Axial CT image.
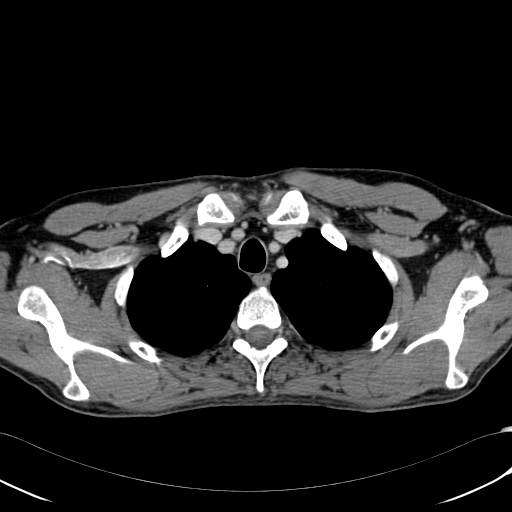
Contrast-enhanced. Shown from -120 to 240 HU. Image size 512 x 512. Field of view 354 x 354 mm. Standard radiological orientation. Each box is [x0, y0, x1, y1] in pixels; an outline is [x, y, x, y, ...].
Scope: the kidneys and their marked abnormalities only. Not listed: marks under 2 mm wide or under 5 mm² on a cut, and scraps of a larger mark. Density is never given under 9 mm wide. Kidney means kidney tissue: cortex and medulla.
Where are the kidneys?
No kidney is on this slice, which lies roughly 27 cm above the level of the kidneys.
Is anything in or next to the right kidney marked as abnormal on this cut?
No.
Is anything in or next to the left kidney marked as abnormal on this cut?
No.